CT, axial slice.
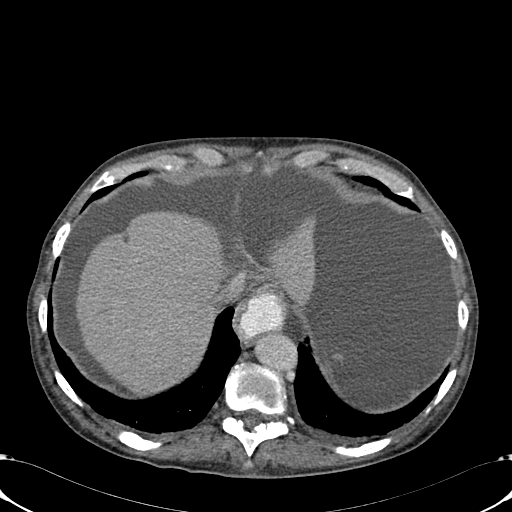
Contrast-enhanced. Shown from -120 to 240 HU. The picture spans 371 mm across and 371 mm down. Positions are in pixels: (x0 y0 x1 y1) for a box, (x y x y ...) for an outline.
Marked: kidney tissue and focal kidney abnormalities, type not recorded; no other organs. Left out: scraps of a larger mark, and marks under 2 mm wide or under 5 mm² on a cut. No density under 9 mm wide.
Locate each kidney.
This slice is roughly 8 cm above the level of the kidneys and shows no kidney.
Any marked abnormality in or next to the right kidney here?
No.
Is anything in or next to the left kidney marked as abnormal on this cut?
No.